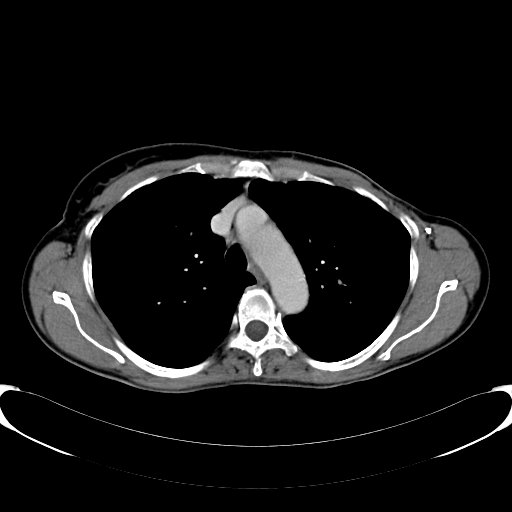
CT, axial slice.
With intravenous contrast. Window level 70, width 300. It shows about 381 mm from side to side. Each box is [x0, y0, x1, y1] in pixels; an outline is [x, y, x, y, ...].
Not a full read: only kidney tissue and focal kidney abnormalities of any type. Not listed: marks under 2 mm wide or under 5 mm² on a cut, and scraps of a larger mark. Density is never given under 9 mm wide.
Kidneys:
The slice lies above the level of the kidneys, by roughly 17 cm; no kidney tissue is cut.